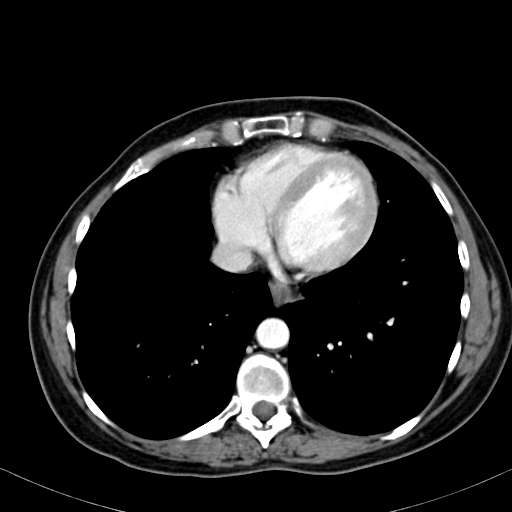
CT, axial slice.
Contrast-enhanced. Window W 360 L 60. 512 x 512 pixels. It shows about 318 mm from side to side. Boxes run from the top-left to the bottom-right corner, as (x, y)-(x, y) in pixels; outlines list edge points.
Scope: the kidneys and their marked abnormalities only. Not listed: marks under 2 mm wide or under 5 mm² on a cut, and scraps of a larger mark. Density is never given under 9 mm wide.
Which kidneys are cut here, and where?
This slice is roughly 7 cm above the level of the kidneys and shows no kidney.
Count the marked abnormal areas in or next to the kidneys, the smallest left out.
None.